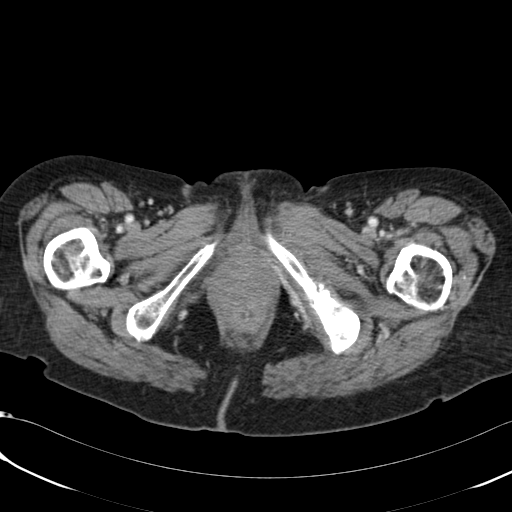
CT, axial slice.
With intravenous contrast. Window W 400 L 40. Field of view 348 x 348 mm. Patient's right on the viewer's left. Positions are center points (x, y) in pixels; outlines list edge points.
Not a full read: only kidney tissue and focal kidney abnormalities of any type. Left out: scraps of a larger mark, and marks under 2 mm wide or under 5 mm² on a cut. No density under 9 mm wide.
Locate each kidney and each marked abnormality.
The slice lies below the level of the kidneys, by about 20 cm; no kidney tissue is cut.